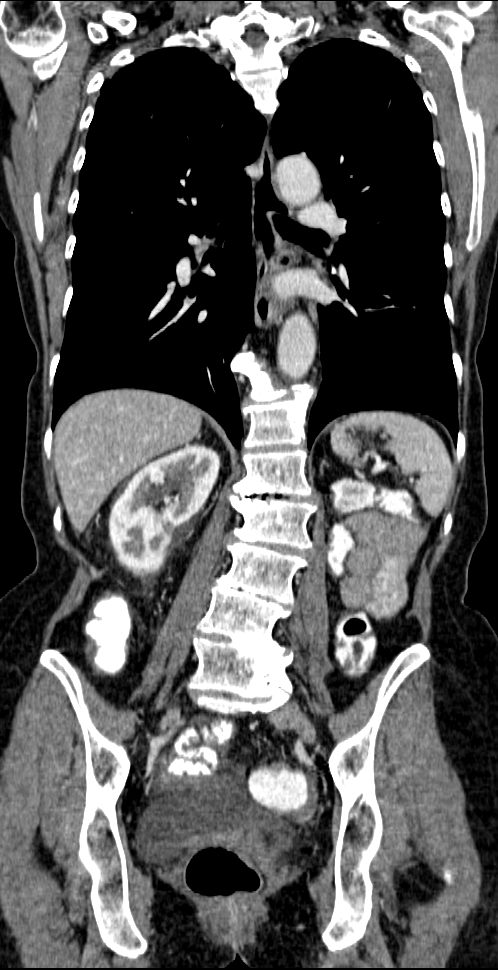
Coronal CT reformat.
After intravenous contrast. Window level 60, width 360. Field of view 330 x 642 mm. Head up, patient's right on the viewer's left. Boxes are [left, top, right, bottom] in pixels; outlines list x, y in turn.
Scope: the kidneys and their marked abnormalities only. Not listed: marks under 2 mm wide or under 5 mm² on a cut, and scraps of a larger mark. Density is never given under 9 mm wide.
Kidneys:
Right kidney [106, 442, 222, 577]. The left kidney is absent.
No focal abnormality is marked in the right kidney on this image.